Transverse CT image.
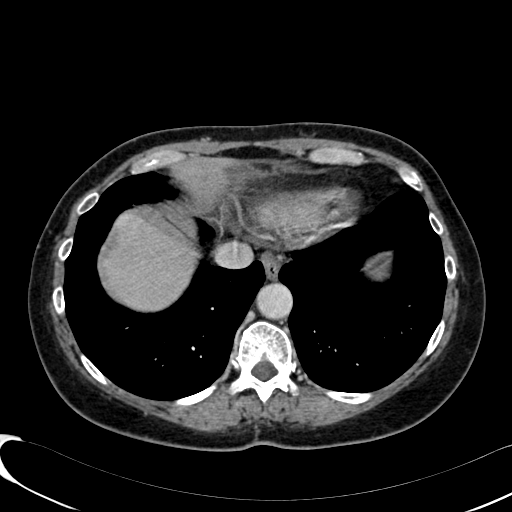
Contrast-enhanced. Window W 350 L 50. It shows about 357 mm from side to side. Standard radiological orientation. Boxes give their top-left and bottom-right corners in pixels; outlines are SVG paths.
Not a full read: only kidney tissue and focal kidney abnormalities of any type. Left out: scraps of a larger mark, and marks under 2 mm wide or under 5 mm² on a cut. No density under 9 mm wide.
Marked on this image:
No kidney is on this slice, which lies about 4 cm above the level of the kidneys.